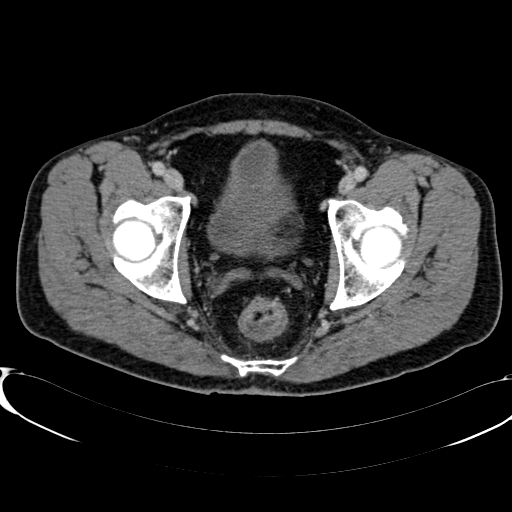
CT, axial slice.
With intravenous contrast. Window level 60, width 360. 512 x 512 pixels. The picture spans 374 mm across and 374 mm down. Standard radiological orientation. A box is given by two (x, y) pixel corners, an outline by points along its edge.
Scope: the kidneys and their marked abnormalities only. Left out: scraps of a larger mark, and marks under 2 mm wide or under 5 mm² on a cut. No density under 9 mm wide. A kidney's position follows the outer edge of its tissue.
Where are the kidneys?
This slice is about 17 cm below the level of the kidneys and shows no kidney.
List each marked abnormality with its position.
None.